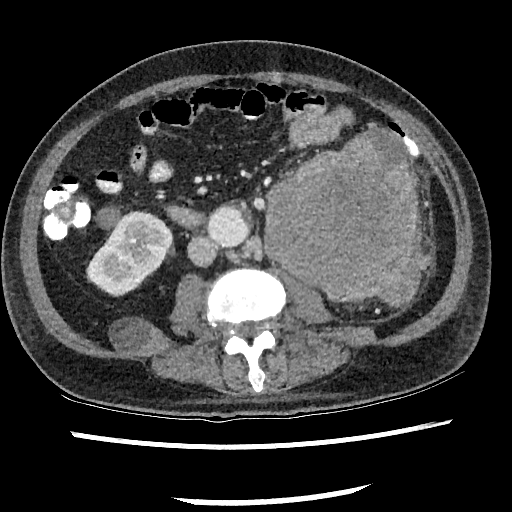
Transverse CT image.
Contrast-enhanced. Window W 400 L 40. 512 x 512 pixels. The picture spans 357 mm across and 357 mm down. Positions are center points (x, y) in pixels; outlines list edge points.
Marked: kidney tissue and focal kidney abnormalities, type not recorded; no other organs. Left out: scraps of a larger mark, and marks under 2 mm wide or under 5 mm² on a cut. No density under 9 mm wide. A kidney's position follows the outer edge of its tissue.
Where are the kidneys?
Right kidney tissue: outline (135, 212) (151, 215) (163, 222) (172, 234) (172, 245) (159, 267) (149, 275) (137, 288) (123, 295) (113, 295) (95, 284) (89, 278) (88, 269) (97, 253) (111, 235) (111, 229) (115, 228) (123, 217) (133, 214), cut through its lower third. No left kidney tissue is outlined on this cut, only the lesion.
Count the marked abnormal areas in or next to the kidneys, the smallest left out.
Two.
- Lesion of the right kidney, anterolateral part, 19 x 15 mm, at center (109, 218); average density 40 HU, darker than the nearby kidney tissue (about 155 HU).
- The left kidney has a lesion of 126 x 119 mm, outline (373, 128) (386, 128) (394, 131) (398, 135) (398, 137) (405, 146) (414, 162) (417, 174) (418, 203) (420, 214) (419, 243) (429, 262) (421, 272) (417, 287) (412, 298) (409, 301) (401, 304) (390, 304) (378, 297) (363, 299) (354, 302) (345, 300) (329, 300) (327, 299) (328, 297) (326, 295) (293, 277) (275, 258) (268, 253) (263, 242) (263, 235) (267, 221) (268, 206) (272, 194) (278, 183) (284, 177) (288, 176) (295, 168) (309, 159) (328, 150) (341, 151) (344, 146) (354, 137); about 60 HU inside.